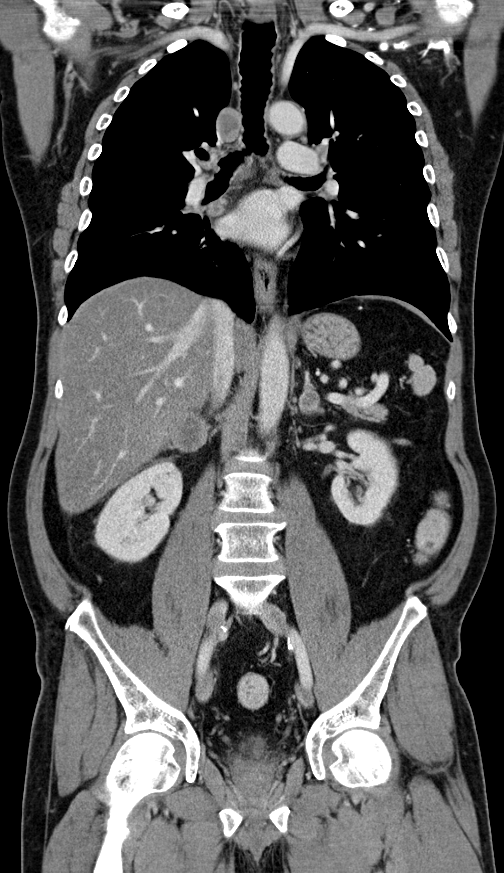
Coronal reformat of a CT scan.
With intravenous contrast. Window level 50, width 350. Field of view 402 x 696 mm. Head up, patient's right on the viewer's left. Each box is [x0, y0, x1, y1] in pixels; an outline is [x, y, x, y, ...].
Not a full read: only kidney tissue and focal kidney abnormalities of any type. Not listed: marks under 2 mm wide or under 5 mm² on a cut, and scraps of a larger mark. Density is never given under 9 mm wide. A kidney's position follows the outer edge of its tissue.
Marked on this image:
Right kidney tissue: [94, 460, 184, 564]. Left kidney [330, 431, 399, 527].
No lesion is recorded in either kidney on this cut.